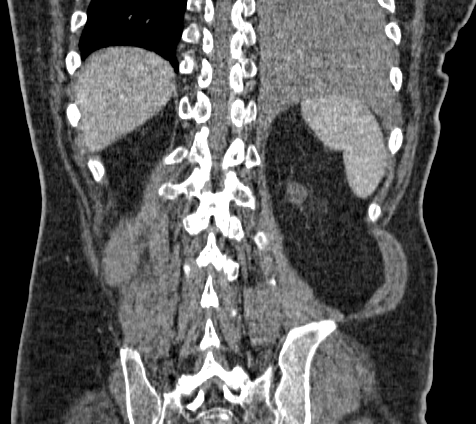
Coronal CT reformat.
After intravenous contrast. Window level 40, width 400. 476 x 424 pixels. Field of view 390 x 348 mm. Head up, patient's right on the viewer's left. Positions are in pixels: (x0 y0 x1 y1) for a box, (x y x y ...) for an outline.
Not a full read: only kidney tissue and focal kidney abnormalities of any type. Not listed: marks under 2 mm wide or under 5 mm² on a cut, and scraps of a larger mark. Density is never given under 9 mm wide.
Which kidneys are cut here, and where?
The right kidney is not seen on this cut. No left kidney tissue is outlined on this cut, only the abnormality.
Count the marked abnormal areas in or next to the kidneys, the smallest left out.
One.
- 20 x 19 mm abnormality of the left kidney, outline (291 183 302 183 307 187 308 196 304 203 301 205 294 205 287 199 285 199 285 192 287 189 287 185 289 185).